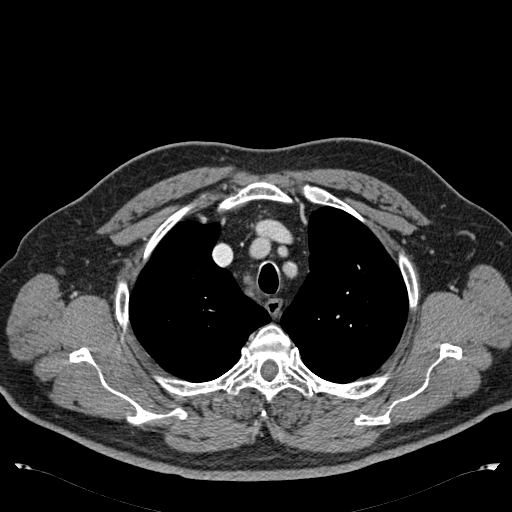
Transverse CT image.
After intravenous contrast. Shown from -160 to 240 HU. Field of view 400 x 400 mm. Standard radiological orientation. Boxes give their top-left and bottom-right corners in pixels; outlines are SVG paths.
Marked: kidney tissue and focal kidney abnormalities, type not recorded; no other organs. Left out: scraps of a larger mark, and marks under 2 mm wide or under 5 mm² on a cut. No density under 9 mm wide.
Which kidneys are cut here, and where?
This slice is about 22 cm above the level of the kidneys and shows no kidney.
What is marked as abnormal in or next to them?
None.